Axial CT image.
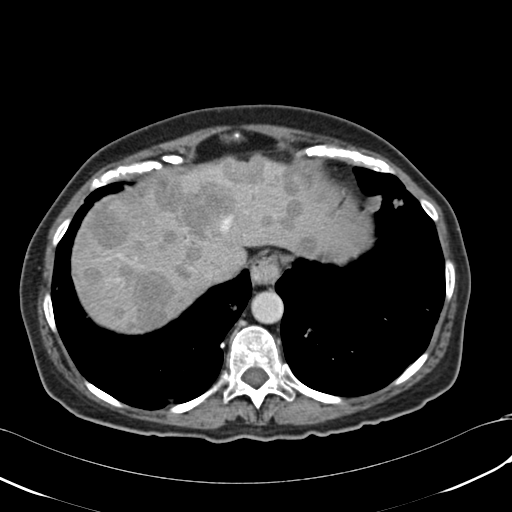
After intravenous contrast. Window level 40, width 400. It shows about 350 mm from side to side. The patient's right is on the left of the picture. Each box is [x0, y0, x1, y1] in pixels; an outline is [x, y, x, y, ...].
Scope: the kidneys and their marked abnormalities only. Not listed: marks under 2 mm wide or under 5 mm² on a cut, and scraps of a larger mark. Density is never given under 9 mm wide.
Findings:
The slice lies above the level of the kidneys, by about 5 cm; no kidney tissue is cut.